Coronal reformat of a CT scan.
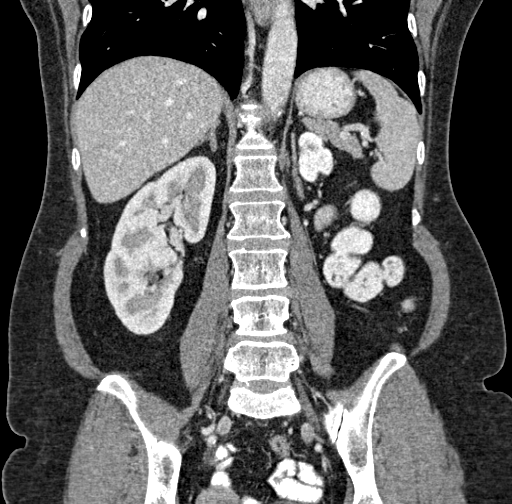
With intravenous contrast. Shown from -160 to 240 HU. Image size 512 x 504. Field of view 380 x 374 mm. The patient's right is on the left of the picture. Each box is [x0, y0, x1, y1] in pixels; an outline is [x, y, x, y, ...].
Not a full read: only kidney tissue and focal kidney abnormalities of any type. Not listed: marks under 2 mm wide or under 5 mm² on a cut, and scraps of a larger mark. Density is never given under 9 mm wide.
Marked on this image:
Right kidney tissue: outline [192, 156, 205, 156, 209, 158, 215, 166, 216, 183, 211, 207, 210, 221, 207, 226, 206, 232, 200, 242, 188, 242, 182, 229, 175, 223, 174, 213, 172, 211, 164, 210, 158, 215, 157, 221, 165, 231, 169, 246, 178, 257, 178, 260, 182, 262, 184, 275, 174, 298, 171, 316, 169, 319, 158, 331, 151, 334, 141, 335, 129, 330, 122, 325, 109, 301, 105, 290, 104, 282, 105, 261, 110, 252, 114, 236, 114, 230, 120, 215, 130, 198, 144, 185, 157, 179, 172, 166]. The left kidney is absent.
No lesion is recorded in the right kidney on this cut.